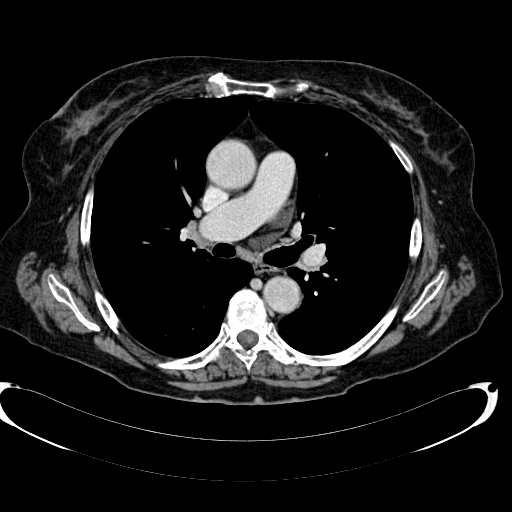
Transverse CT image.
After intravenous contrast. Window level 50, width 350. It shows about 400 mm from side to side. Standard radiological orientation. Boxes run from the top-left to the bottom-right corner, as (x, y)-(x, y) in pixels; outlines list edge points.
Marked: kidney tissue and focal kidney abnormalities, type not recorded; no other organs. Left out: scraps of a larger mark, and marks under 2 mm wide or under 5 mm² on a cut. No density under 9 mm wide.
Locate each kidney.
This slice is roughly 16 cm above the level of the kidneys and shows no kidney.
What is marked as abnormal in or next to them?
None.